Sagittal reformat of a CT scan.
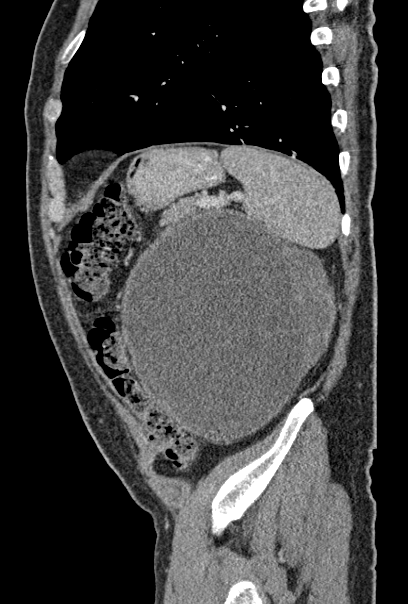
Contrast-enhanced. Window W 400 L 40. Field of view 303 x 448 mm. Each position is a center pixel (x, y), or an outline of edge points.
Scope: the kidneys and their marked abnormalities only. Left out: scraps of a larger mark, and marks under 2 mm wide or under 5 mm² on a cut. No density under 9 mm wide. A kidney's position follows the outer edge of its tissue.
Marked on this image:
Left kidney tissue: outline (282, 241) (310, 253) (318, 258) (324, 264) (326, 267) (329, 284) (336, 300) (335, 315) (329, 340) (326, 347) (312, 362) (309, 356) (306, 340) (303, 333) (303, 321) (298, 312) (293, 282) (286, 264) (284, 256) (284, 245).
171 by 138 mm lesion of the left kidney, outline (210, 210) (224, 210) (236, 212) (247, 217) (251, 217) (260, 227) (275, 234) (283, 242) (284, 255) (289, 271) (292, 276) (298, 310) (303, 320) (303, 331) (307, 342) (309, 355) (312, 361) (306, 375) (288, 402) (280, 410) (280, 413) (270, 423) (257, 432) (234, 440) (208, 439) (191, 433) (184, 429) (142, 387) (134, 373) (133, 364) (130, 356) (129, 344) (122, 334) (121, 308) (123, 295) (129, 277) (138, 260) (157, 240) (165, 234) (168, 228) (186, 220) (199, 212); attenuation near 15 HU, near water density.